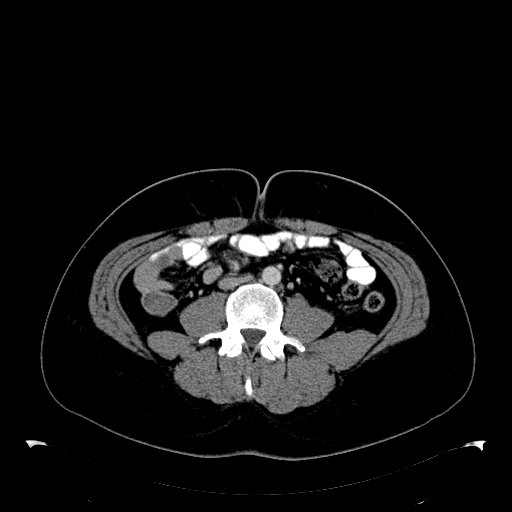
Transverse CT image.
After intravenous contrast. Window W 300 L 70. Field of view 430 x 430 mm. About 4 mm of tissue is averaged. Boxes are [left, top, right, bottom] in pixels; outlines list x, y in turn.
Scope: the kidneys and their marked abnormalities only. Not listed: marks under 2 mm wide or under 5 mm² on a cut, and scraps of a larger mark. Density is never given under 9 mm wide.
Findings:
This slice is about 3 cm below the level of the kidneys and shows no kidney.